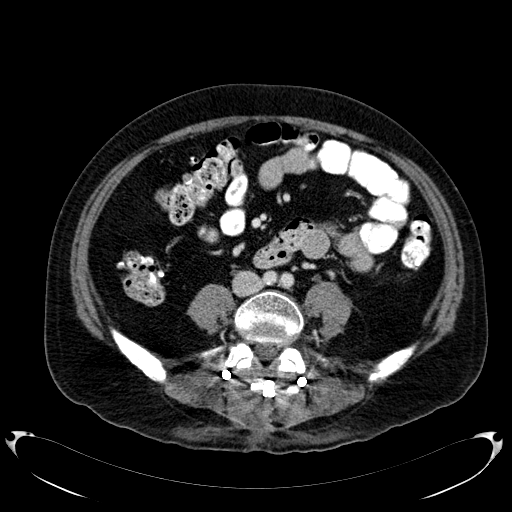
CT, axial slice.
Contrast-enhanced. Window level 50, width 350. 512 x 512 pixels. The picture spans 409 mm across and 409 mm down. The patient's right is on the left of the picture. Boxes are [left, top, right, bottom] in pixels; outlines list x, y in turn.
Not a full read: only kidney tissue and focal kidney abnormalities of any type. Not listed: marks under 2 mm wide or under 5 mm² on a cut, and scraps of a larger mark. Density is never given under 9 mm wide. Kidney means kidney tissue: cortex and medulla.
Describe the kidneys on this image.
The slice lies below the level of the kidneys, by roughly 3 cm; no kidney tissue is cut.